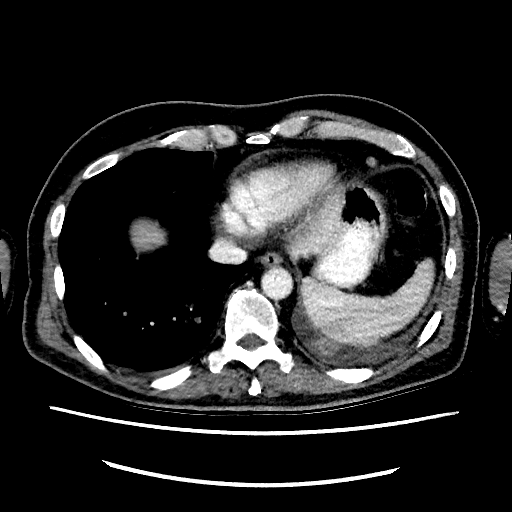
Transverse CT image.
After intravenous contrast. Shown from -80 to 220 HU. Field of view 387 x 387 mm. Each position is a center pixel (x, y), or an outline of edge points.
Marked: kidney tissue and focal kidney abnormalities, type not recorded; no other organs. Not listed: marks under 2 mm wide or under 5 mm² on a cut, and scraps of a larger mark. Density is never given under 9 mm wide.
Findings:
The slice lies above the level of the kidney, by roughly 6 cm; no kidney tissue is cut.